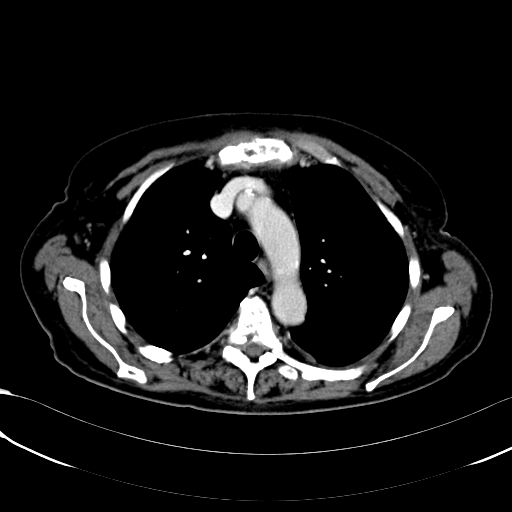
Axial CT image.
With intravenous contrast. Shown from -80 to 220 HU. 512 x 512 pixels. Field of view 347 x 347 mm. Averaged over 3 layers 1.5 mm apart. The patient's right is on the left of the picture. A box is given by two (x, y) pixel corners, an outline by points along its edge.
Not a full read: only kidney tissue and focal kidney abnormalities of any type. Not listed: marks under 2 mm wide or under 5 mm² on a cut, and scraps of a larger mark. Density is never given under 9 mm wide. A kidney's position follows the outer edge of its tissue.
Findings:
The slice lies above the level of the kidneys, by about 16 cm; no kidney tissue is cut.